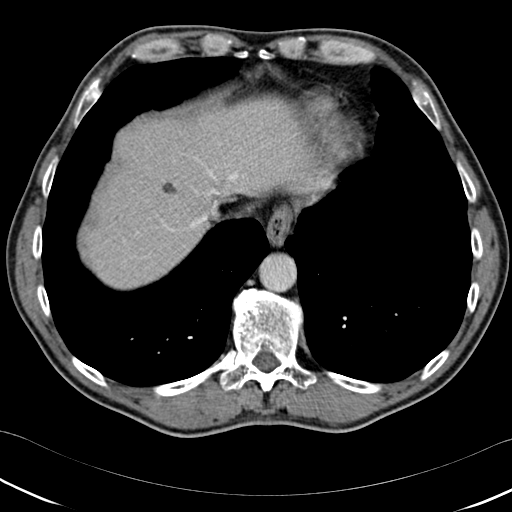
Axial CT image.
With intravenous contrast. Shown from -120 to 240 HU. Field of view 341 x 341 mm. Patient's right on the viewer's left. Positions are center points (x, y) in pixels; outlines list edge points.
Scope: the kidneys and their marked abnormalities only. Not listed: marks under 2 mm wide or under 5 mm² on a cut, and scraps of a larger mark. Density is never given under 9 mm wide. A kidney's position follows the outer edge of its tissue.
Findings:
This slice is roughly 3 cm above the level of the kidneys and shows no kidney.